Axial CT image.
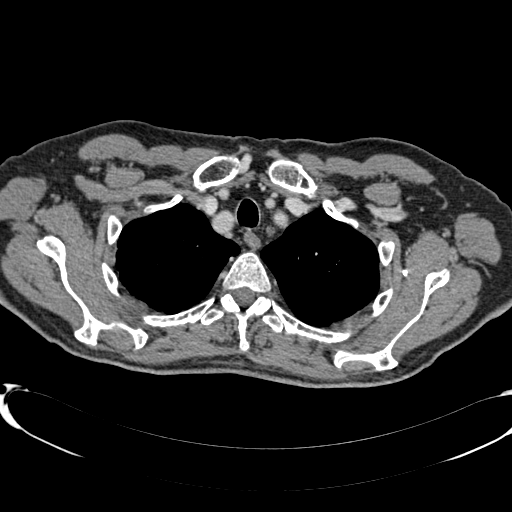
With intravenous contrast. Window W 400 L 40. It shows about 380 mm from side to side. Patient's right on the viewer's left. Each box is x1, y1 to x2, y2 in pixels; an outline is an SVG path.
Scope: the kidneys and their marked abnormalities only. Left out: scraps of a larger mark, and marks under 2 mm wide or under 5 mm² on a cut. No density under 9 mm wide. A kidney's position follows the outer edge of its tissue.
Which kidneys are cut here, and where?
This slice is roughly 28 cm above the level of the kidney and shows no kidney.
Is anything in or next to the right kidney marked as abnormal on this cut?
No.
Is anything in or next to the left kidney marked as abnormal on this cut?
No.